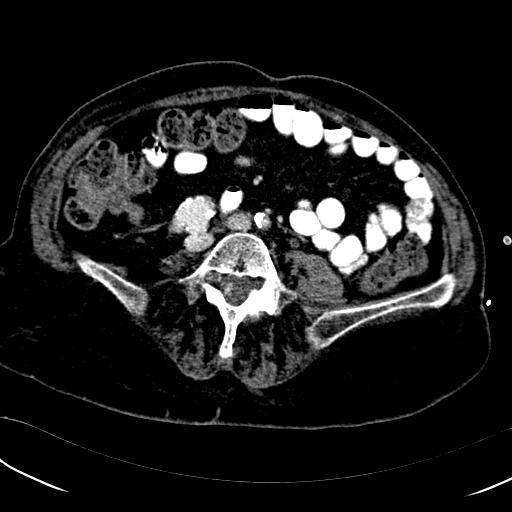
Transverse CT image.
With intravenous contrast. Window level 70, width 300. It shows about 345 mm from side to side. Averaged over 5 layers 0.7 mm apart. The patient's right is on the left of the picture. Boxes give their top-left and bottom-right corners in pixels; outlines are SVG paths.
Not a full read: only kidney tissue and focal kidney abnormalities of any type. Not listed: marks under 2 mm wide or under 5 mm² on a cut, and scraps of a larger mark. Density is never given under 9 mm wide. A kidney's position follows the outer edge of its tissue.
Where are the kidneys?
This slice is about 4 cm below the level of the kidney and shows no kidney.
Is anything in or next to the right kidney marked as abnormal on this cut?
No.
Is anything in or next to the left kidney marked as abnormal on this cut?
No.